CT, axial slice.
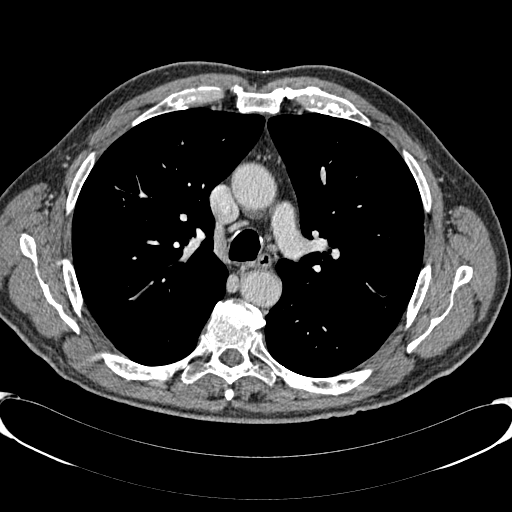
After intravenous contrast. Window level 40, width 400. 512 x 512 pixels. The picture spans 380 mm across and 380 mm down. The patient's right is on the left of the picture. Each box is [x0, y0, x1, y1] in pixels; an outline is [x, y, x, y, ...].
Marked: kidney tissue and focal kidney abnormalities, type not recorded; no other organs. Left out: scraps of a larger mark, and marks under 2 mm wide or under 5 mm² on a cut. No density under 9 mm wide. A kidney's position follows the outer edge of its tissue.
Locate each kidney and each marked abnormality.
No kidney is on this slice, which lies roughly 18 cm above the level of the kidneys.